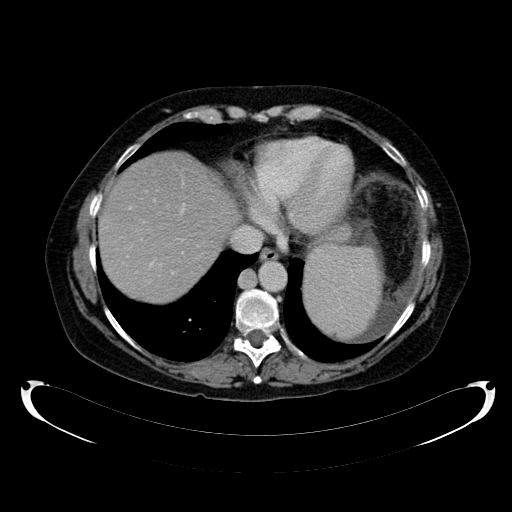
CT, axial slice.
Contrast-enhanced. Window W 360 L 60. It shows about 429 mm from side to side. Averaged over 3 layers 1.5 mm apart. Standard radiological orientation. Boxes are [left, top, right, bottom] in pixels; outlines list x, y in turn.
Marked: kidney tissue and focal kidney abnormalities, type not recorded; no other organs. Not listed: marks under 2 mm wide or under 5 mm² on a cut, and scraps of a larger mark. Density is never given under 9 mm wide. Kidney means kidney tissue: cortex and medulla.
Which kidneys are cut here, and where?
This slice is about 6 cm above the level of the kidney and shows no kidney.
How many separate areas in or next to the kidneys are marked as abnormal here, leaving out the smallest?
None.